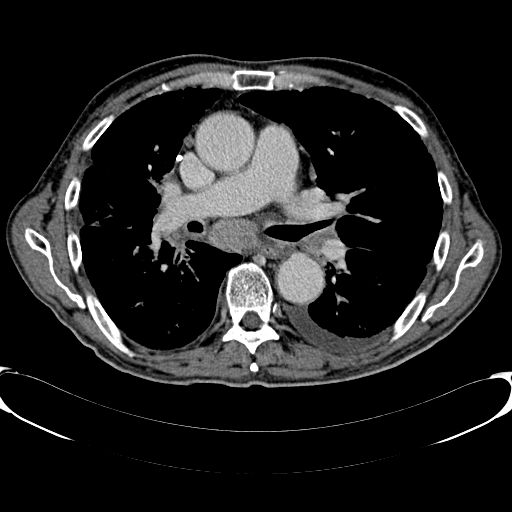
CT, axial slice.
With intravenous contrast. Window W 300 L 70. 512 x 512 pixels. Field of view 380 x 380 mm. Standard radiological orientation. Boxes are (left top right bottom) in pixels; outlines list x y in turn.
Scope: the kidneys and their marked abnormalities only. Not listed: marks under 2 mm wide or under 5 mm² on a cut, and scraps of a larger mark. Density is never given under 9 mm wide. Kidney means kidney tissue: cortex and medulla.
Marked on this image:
The slice lies above the level of the kidneys, by about 14 cm; no kidney tissue is cut.